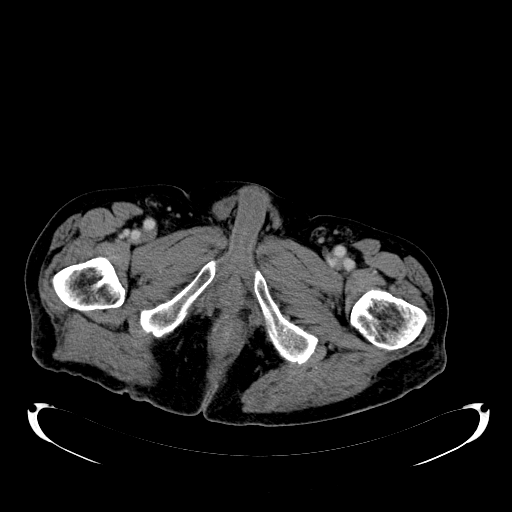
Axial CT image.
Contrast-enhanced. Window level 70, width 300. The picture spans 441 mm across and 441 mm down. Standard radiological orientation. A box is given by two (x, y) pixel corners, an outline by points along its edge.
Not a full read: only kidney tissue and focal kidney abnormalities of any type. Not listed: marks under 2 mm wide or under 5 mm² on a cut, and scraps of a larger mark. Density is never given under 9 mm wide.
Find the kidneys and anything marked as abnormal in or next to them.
No kidney is on this slice, which lies about 18 cm below the level of the kidneys.